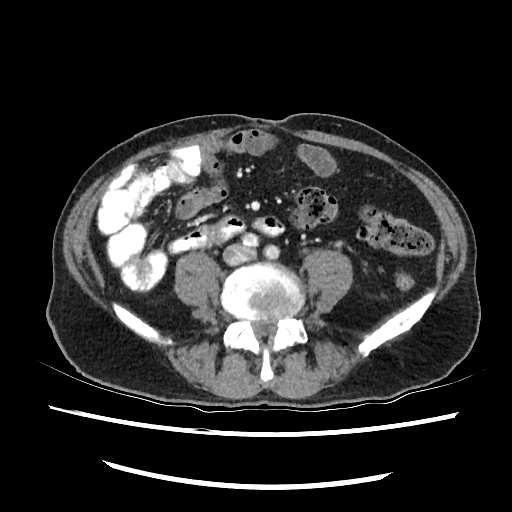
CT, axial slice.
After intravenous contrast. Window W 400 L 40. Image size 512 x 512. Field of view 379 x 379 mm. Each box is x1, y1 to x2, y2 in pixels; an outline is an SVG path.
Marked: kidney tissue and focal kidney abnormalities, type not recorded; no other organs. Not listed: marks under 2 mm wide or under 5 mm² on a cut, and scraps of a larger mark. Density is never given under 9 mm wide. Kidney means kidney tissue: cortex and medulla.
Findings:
No kidney is on this slice, which lies about 4 cm below the level of the kidneys.